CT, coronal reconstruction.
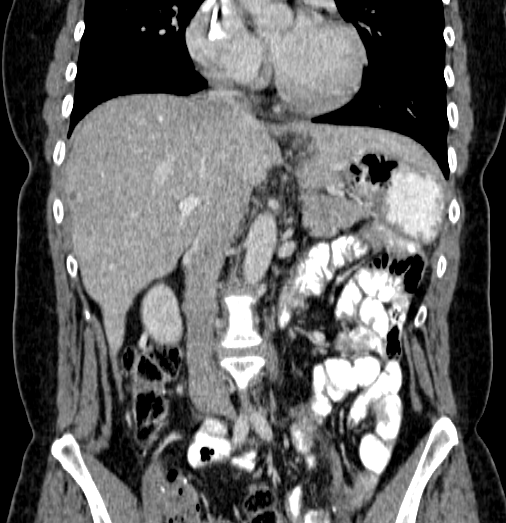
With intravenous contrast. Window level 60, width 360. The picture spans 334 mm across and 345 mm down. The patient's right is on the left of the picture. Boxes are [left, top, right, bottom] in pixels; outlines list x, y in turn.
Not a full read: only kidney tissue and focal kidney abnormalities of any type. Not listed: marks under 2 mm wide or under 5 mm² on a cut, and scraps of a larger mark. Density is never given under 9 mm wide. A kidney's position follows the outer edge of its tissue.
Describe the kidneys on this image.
Right kidney tissue: [140, 280, 185, 350]. The left kidney is not seen on this cut.
The right kidney shows no marked abnormality here.